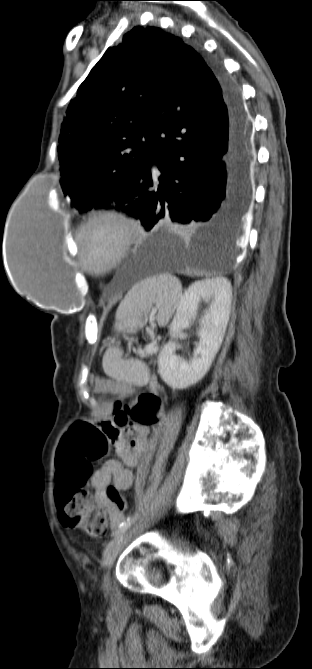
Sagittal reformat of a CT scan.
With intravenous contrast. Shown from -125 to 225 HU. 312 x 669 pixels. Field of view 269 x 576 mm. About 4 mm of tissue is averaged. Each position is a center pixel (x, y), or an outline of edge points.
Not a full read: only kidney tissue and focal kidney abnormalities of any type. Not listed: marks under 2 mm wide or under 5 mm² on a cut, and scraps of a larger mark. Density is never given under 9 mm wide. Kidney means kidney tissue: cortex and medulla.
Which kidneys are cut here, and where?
Left kidney tissue: outline (221, 275) (225, 276) (231, 282) (232, 299) (229, 320) (226, 327) (226, 335) (222, 341) (217, 356) (209, 371) (196, 384) (189, 388) (180, 390) (170, 388) (161, 378) (158, 369) (158, 358) (160, 348) (165, 343) (168, 343) (171, 339) (169, 328) (172, 323) (173, 317) (177, 311) (178, 298) (195, 281) (210, 279) (212, 277) (218, 277).
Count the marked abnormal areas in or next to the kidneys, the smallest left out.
One.
Lesion of the left kidney, at center (199, 356); under 5 mm on this cut.